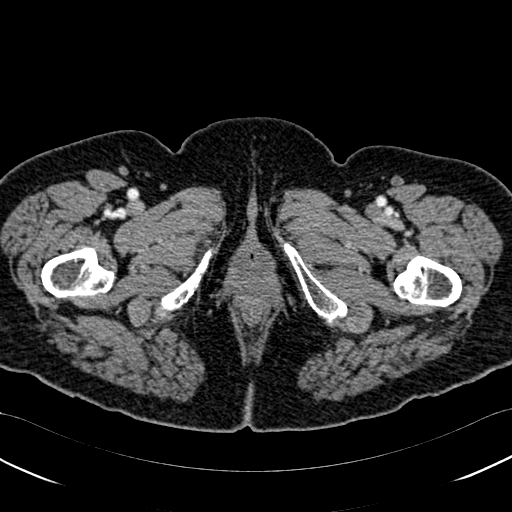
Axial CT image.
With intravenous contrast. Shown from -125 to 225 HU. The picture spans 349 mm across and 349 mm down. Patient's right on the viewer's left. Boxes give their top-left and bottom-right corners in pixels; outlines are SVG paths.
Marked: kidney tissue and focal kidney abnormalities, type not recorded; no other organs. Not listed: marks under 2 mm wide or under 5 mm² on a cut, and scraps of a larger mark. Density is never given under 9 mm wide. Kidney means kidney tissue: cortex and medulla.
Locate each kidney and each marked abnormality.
This slice is roughly 21 cm below the level of the kidneys and shows no kidney.